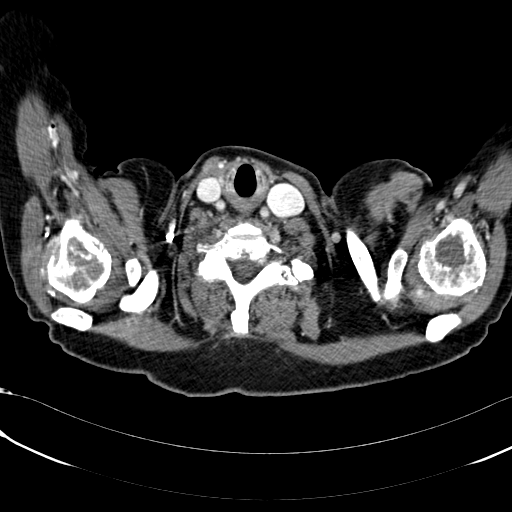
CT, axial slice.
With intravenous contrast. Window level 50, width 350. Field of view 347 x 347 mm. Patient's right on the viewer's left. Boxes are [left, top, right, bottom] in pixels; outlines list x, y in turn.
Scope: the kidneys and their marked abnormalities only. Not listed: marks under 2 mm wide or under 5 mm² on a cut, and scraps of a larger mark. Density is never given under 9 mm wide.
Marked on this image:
The slice lies above the level of the kidneys, by about 24 cm; no kidney tissue is cut.